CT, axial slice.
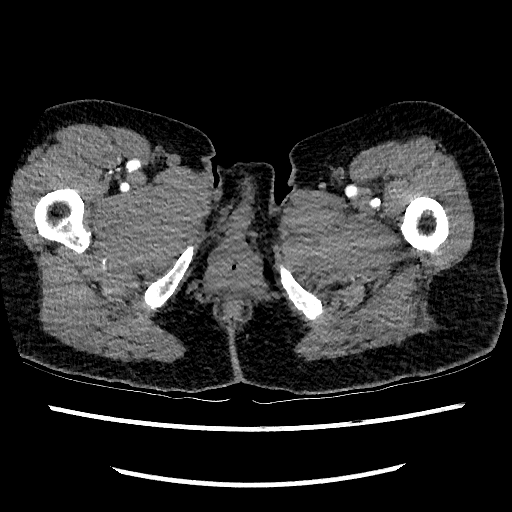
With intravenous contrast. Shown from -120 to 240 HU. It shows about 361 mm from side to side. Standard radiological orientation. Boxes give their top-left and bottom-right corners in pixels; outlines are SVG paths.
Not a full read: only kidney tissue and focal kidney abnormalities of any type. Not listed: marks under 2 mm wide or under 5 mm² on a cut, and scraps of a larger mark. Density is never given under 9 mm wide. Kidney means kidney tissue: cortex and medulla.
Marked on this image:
The slice lies below the level of the kidneys, by roughly 20 cm; no kidney tissue is cut.